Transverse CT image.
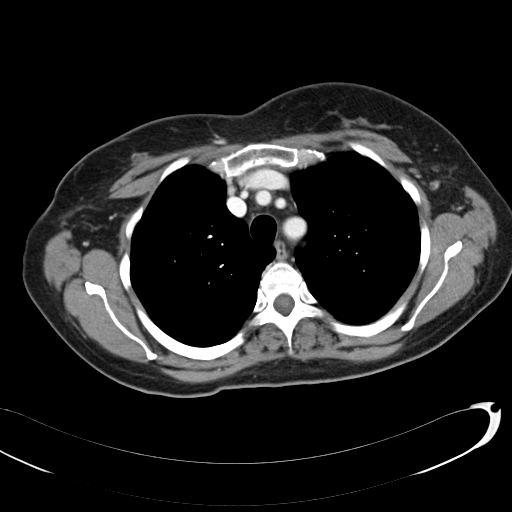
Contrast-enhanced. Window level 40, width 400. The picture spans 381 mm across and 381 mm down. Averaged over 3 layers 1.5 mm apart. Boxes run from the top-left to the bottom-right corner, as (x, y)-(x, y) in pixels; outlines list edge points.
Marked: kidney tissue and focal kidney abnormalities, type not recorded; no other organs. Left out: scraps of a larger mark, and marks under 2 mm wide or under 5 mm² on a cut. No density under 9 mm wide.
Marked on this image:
This slice is about 21 cm above the level of the kidneys and shows no kidney.